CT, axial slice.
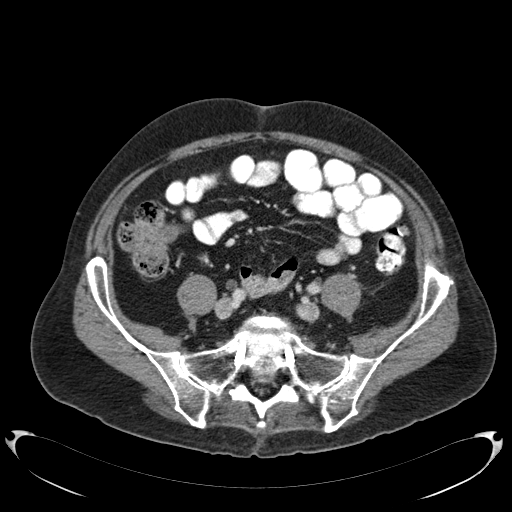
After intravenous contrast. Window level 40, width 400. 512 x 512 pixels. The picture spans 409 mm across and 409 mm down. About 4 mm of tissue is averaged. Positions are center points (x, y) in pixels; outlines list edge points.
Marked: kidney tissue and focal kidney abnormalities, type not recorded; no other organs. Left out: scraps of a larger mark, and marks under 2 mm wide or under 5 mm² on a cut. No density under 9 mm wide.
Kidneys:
This slice is about 7 cm below the level of the kidneys and shows no kidney.